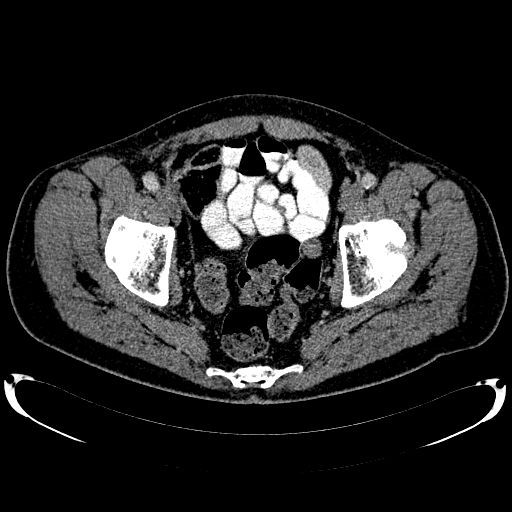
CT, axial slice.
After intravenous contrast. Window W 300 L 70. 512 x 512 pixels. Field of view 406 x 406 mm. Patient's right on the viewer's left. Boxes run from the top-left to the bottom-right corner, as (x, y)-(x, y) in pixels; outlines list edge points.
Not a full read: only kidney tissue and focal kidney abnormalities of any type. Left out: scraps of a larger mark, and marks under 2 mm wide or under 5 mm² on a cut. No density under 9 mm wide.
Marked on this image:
The slice lies below the level of the kidneys, by roughly 15 cm; no kidney tissue is cut.